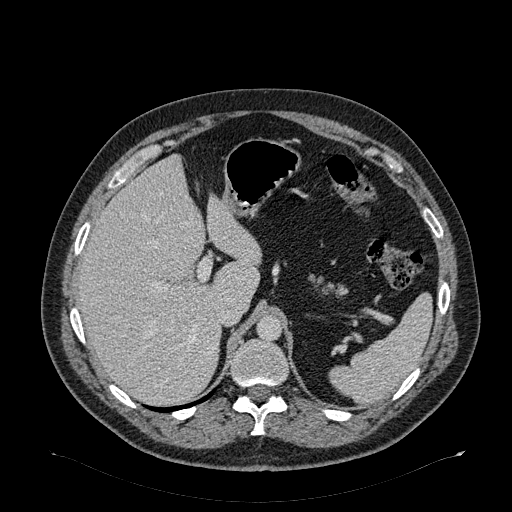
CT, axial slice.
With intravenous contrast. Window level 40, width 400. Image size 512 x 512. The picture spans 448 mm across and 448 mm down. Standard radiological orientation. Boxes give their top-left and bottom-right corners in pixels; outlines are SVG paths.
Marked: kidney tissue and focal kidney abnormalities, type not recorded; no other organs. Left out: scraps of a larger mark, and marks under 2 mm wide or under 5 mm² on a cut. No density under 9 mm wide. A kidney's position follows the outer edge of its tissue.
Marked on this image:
This slice is less than 3 cm above the level of the kidneys and shows no kidney.